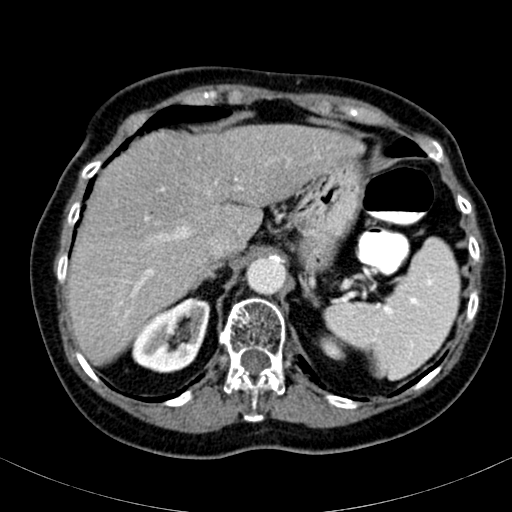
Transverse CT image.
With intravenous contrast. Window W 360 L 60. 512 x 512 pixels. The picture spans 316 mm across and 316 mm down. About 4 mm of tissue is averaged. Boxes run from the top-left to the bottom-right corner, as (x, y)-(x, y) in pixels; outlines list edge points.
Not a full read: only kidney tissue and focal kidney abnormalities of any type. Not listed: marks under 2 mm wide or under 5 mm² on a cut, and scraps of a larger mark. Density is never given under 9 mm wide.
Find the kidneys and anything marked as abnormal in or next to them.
Right kidney tissue: (132, 298)-(211, 375), at the level of its upper third. Left kidney (320, 338)-(344, 360).
No abnormality is recorded in either kidney on this cut.